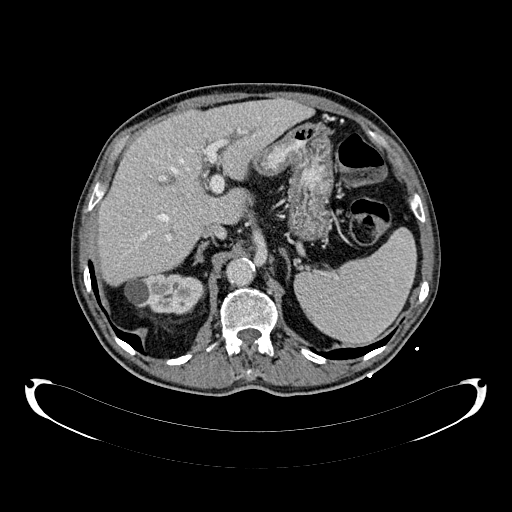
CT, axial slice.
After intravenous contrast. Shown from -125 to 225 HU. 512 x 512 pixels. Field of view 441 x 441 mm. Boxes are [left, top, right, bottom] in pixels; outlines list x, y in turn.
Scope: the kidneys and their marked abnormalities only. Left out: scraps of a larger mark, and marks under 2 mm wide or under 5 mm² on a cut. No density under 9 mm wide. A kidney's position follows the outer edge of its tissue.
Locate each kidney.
Right kidney tissue: outline [170, 274, 188, 276, 197, 280, 201, 284, 203, 288, 202, 299, 193, 310, 181, 315, 176, 315, 172, 313, 152, 313, 145, 308, 137, 306, 146, 302, 150, 295, 149, 289, 143, 279, 153, 275, 164, 275, 166, 278, 167, 278]. No left kidney on this image.
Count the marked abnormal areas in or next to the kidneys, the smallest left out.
Four.
- Focal abnormality of the right kidney, lateral part, 24 mm, at [123, 277, 151, 305]; mean about 5 HU, close to water in density.
- Focal abnormality of the right kidney, at [163, 272, 171, 279]; under 5 mm on this cut.
- 8 mm focal abnormality of the right kidney, at [171, 281, 180, 292].
- Focal abnormality of the right kidney, at [179, 301, 187, 308]; smaller than 5 mm in this plane.